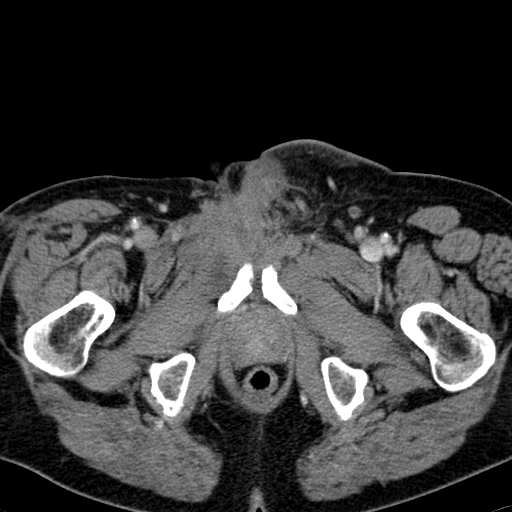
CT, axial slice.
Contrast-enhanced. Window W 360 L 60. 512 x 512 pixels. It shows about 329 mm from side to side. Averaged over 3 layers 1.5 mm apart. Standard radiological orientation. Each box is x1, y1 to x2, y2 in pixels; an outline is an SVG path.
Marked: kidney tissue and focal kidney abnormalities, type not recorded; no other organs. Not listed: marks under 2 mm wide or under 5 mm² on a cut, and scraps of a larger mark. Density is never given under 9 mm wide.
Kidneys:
No kidney is on this slice, which lies about 19 cm below the level of the kidneys.